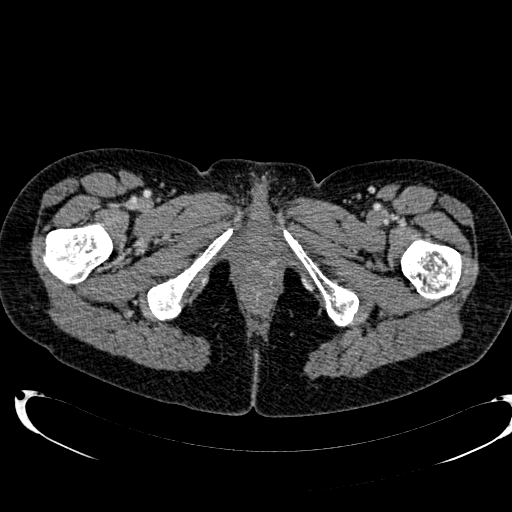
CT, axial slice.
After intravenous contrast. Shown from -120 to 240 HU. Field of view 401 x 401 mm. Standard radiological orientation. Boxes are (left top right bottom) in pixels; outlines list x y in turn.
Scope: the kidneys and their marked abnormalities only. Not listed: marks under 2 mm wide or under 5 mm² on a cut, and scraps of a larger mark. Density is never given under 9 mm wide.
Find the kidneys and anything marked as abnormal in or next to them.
This slice is roughly 18 cm below the level of the kidneys and shows no kidney.